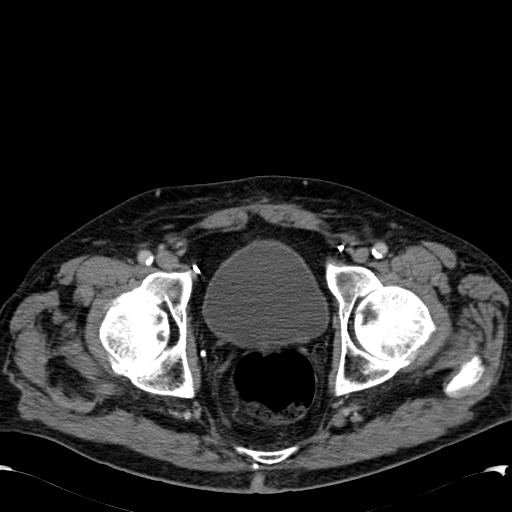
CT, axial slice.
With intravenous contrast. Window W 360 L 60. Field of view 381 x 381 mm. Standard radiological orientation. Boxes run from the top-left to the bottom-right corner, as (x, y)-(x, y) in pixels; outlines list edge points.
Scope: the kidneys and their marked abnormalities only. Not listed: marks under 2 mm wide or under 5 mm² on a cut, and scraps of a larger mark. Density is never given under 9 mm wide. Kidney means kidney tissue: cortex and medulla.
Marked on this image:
This slice is roughly 18 cm below the level of the kidneys and shows no kidney.